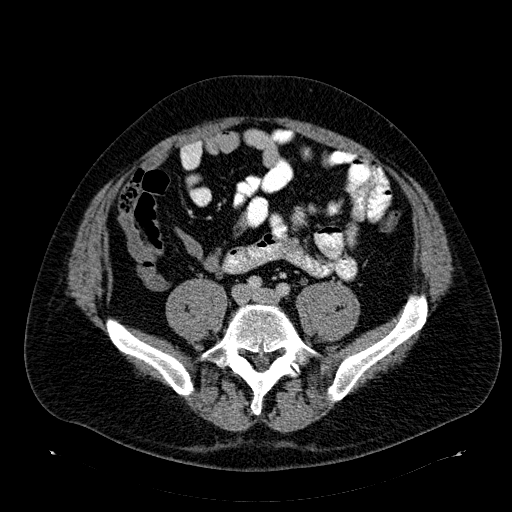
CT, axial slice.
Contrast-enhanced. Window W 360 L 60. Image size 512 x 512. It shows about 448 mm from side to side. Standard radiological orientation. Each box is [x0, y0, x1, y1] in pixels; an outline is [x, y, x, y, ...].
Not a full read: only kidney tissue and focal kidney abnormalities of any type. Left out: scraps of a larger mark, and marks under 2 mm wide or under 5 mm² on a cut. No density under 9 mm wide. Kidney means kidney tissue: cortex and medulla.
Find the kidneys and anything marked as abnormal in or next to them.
The slice lies below the level of the kidneys, by roughly 6 cm; no kidney tissue is cut.